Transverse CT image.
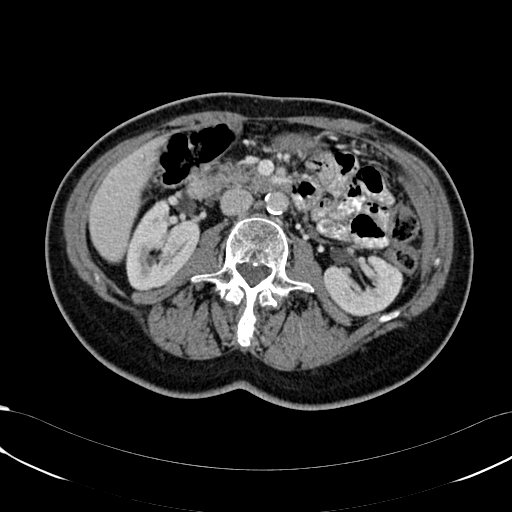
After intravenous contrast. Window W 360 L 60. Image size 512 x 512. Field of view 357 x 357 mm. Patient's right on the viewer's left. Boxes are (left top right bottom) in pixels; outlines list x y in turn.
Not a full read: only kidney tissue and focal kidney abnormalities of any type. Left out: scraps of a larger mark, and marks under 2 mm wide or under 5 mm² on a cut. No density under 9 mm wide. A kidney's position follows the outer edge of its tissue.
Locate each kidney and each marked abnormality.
Right kidney (124 199 201 292). Left kidney tissue: (322 255 404 318), cut through its mid portion.
No focal abnormality is recorded in either kidney on this cut.